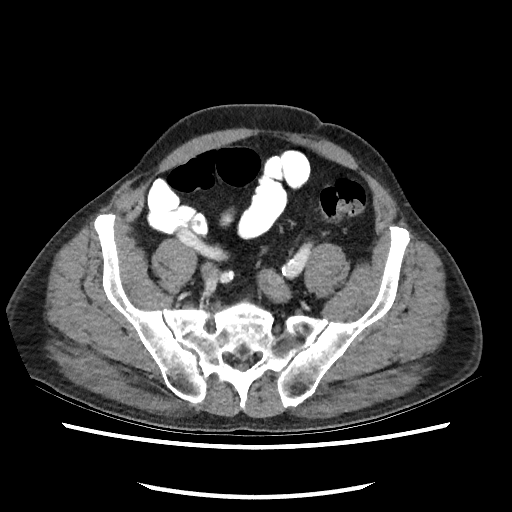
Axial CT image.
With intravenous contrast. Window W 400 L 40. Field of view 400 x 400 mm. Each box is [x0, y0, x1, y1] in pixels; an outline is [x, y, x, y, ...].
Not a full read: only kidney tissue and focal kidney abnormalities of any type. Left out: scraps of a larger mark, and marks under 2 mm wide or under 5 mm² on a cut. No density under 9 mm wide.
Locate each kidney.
The slice lies below the level of the kidneys, by about 10 cm; no kidney tissue is cut.
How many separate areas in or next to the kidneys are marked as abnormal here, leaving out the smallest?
None.